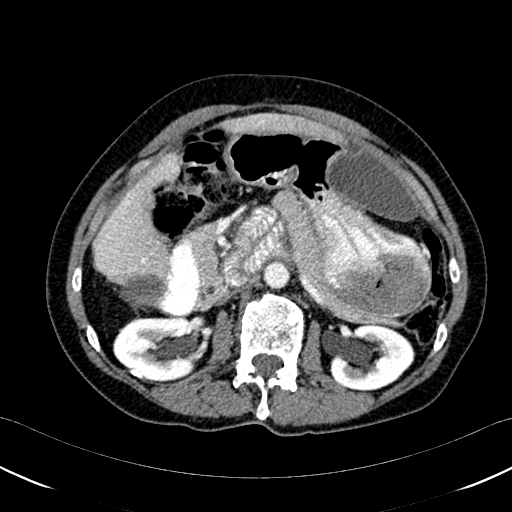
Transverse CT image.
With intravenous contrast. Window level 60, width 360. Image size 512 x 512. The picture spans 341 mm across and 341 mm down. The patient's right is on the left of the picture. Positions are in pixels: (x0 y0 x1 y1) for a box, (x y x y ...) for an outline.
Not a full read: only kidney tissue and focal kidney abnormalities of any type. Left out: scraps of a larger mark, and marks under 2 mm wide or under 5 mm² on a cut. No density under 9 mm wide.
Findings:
The right renal parenchyma is at (112 317 194 383), at the level of its mid portion. Left kidney (329 323 416 393).
No abnormality is recorded in either kidney on this cut.